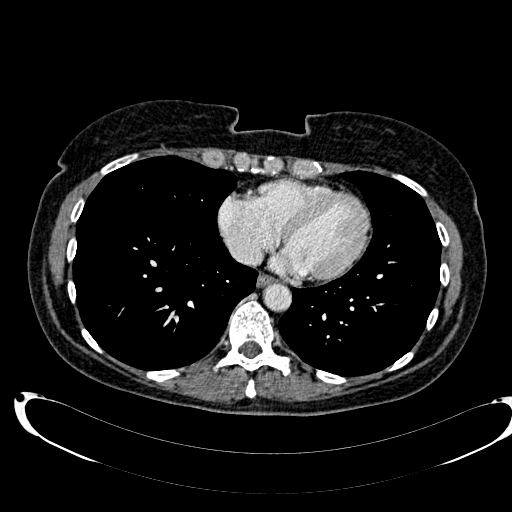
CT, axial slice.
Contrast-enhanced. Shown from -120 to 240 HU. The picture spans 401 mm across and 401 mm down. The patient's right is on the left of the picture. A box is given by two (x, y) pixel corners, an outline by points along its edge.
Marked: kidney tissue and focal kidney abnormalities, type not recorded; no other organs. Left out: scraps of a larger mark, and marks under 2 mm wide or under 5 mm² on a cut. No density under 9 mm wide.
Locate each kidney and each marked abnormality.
No kidney is on this slice, which lies about 9 cm above the level of the kidneys.